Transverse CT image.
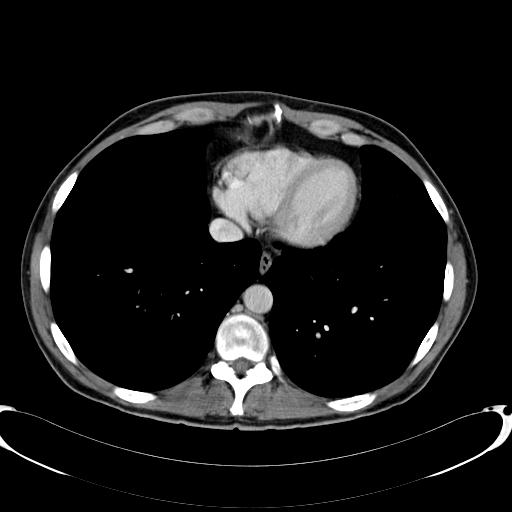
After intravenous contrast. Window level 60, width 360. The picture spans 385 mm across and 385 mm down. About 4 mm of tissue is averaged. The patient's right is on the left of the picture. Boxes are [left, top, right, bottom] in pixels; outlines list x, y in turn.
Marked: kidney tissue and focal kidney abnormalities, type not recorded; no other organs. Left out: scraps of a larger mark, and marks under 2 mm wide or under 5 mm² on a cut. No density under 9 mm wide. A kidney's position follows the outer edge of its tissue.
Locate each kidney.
This slice is about 8 cm above the level of the kidneys and shows no kidney.
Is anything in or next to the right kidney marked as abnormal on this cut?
No.
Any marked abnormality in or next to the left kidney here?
No.